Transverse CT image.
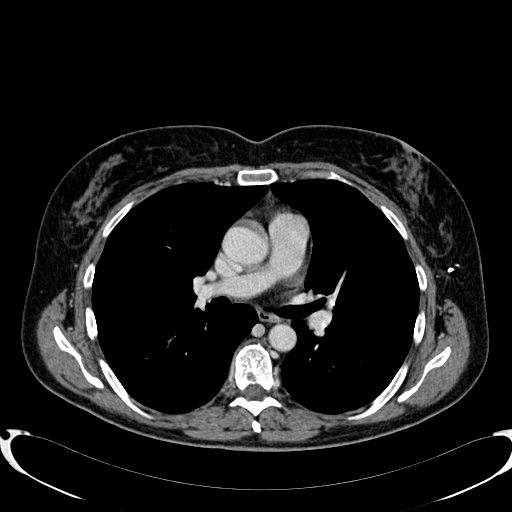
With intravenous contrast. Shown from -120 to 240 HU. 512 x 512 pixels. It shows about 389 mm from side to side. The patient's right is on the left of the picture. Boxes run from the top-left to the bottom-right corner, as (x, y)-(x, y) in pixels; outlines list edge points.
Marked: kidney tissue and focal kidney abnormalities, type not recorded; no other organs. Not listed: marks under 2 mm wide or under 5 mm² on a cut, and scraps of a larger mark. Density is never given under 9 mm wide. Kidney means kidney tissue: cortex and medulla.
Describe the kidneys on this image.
No kidney is on this slice, which lies roughly 13 cm above the level of the kidneys.